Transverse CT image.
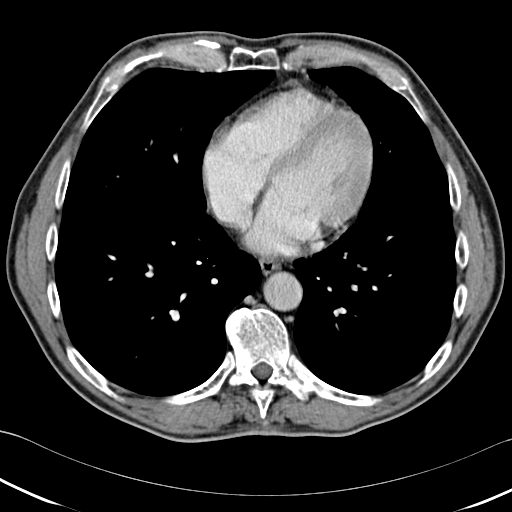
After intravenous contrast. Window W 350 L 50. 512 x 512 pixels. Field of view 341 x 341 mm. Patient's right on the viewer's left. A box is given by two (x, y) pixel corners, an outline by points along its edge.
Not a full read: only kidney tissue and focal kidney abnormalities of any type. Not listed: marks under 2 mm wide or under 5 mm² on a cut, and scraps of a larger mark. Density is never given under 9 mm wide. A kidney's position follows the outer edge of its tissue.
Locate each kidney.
No kidney is on this slice, which lies about 7 cm above the level of the kidneys.
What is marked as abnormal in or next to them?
None.